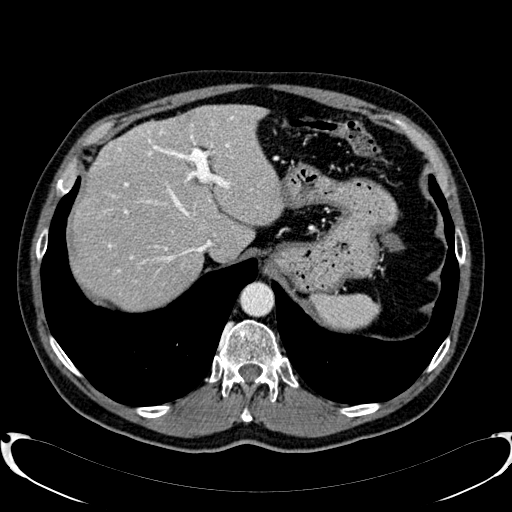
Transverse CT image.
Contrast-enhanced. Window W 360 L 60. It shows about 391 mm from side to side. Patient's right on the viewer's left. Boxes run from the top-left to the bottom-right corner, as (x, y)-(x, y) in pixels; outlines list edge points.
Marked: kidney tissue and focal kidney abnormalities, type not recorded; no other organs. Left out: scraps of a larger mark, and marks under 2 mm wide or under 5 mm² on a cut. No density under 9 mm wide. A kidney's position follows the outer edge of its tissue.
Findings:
The slice lies above the level of the kidney, by roughly 5 cm; no kidney tissue is cut.